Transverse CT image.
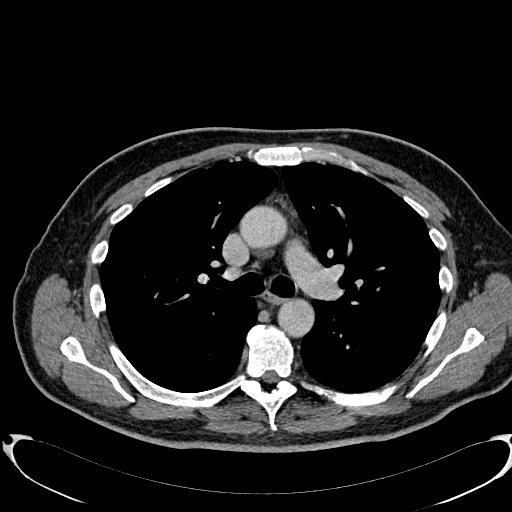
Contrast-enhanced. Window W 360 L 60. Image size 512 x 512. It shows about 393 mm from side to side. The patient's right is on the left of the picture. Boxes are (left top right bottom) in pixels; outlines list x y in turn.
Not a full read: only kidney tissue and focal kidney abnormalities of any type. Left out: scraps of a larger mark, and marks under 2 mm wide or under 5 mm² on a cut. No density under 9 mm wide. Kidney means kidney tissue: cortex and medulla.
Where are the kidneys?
The slice lies above the level of the kidneys, by roughly 19 cm; no kidney tissue is cut.
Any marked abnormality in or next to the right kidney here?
No.
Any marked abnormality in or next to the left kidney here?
No.